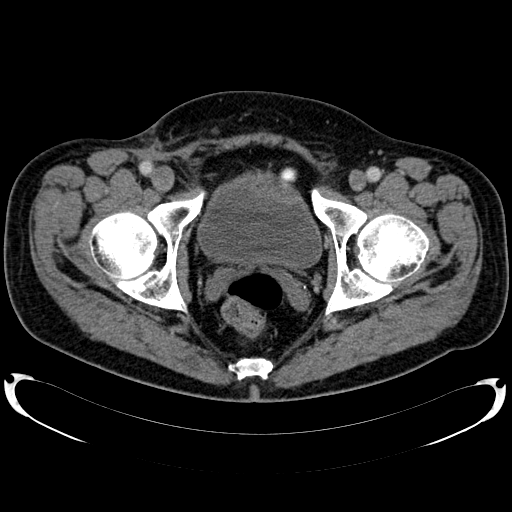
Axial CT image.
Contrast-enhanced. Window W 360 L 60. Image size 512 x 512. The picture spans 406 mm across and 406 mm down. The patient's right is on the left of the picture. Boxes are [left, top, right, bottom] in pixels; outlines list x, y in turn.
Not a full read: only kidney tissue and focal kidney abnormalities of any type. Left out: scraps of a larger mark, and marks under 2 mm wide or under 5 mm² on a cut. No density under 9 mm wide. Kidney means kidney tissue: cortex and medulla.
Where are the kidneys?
No kidney is on this slice, which lies roughly 18 cm below the level of the kidneys.
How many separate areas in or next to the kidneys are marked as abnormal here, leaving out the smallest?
None.